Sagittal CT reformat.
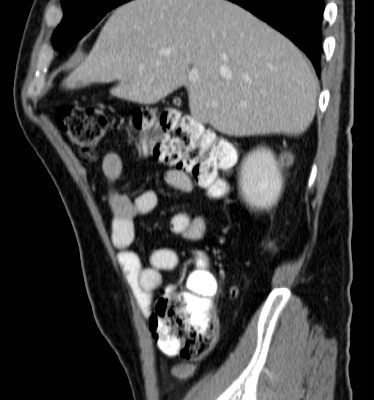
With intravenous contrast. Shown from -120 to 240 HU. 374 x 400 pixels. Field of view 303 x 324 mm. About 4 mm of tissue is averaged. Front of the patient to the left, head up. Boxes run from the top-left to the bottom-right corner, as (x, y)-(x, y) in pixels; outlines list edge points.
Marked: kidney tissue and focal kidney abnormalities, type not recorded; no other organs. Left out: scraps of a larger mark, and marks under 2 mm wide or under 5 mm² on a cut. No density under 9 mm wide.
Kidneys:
Right kidney tissue: (239, 146)-(284, 209).
No focal abnormality is recorded in the right kidney on this cut.